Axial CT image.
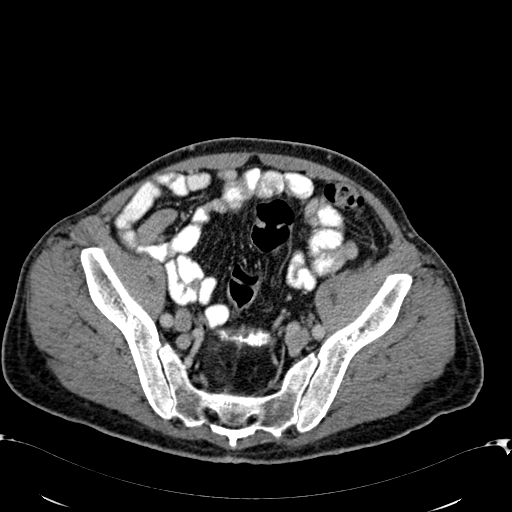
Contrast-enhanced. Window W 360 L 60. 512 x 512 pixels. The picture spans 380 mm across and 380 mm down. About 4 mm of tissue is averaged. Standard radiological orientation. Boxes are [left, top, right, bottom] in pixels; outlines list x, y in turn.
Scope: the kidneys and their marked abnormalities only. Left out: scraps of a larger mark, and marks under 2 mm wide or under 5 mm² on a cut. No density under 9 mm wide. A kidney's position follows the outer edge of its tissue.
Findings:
No kidney is on this slice, which lies roughly 4 cm below the level of the kidneys.